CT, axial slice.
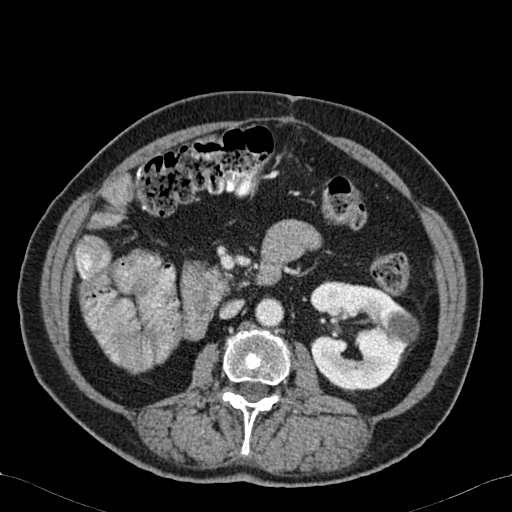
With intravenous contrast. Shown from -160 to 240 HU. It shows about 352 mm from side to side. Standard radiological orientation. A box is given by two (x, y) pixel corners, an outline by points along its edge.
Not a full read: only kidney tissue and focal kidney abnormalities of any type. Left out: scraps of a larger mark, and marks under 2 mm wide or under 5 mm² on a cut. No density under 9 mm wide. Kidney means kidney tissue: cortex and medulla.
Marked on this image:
There is no right kidney. Left kidney tissue: outline (326, 282) (346, 282) (380, 290) (386, 293) (405, 311) (394, 313) (392, 315) (389, 319) (388, 328) (385, 333) (390, 339) (401, 340) (407, 345) (403, 351) (395, 371) (387, 380) (377, 388) (372, 390) (340, 388) (329, 381) (320, 372) (313, 360) (313, 342) (316, 339) (327, 337) (331, 339) (340, 339) (345, 341) (346, 350) (342, 355) (343, 359) (348, 359) (352, 361) (363, 361) (364, 357) (361, 354) (358, 347) (358, 336) (359, 333) (368, 330) (373, 326) (373, 325) (368, 322) (368, 316) (363, 312) (353, 314) (348, 313) (344, 309) (340, 308) (329, 308) (329, 309) (333, 309) (328, 311) (316, 310) (312, 306) (312, 293) (318, 286), cut through its interpolar region.
Focal abnormality of the left kidney, lateral part, 25 mm, outline (397, 312) (409, 312) (421, 323) (421, 332) (419, 333) (417, 339) (411, 344) (403, 343) (400, 340) (396, 339) (389, 339) (385, 334) (388, 327) (389, 318) (391, 317) (393, 313); average density 15 HU, darker than the nearby kidney tissue (about 170 HU).